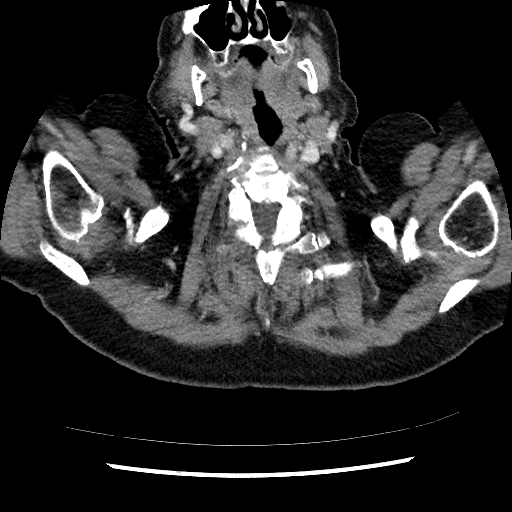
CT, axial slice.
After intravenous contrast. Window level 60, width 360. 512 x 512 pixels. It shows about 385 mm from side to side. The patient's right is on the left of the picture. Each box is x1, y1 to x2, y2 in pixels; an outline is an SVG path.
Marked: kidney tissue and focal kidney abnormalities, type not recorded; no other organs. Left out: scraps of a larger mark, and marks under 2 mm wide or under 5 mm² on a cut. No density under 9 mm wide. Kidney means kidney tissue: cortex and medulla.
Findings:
No kidney is on this slice, which lies roughly 22 cm above the level of the kidneys.